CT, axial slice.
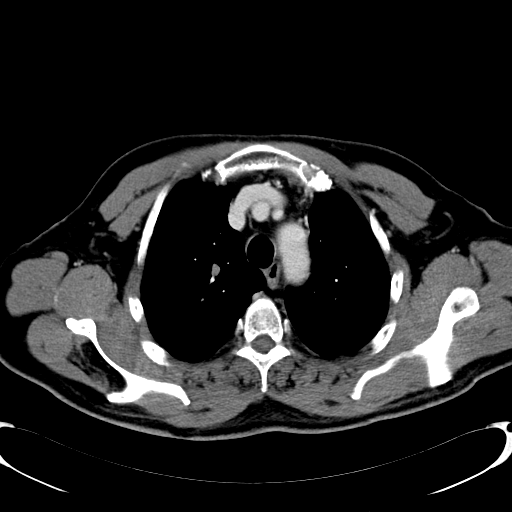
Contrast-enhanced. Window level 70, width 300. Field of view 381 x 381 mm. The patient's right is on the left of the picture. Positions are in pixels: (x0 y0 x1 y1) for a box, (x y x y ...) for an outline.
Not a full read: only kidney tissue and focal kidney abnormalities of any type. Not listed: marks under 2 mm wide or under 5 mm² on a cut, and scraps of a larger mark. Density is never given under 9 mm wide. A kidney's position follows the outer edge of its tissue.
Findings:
No kidney is on this slice, which lies roughly 23 cm above the level of the kidneys.